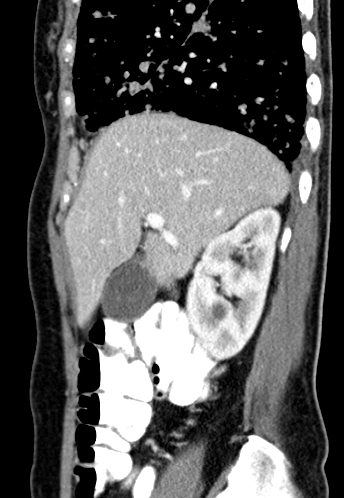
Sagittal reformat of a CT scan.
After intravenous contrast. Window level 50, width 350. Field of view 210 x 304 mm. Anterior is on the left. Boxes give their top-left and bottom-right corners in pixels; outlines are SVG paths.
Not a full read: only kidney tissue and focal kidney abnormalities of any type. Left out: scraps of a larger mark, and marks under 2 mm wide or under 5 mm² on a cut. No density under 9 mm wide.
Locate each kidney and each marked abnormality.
Right kidney tissue: outline M263 208L273 209L279 212L281 217V226L276 242L273 268L263 310L254 333L241 350L230 358L217 360L208 352L203 341L197 335L191 324L188 316V290L195 275L196 268L209 244L241 222L250 213Z.
The right kidney has a focal abnormality of 1.2 x 1.0 cm, at x1=207 y1=302 x2=229 y2=321; mean about 30 HU, darker than the nearby kidney tissue (about 160 HU).